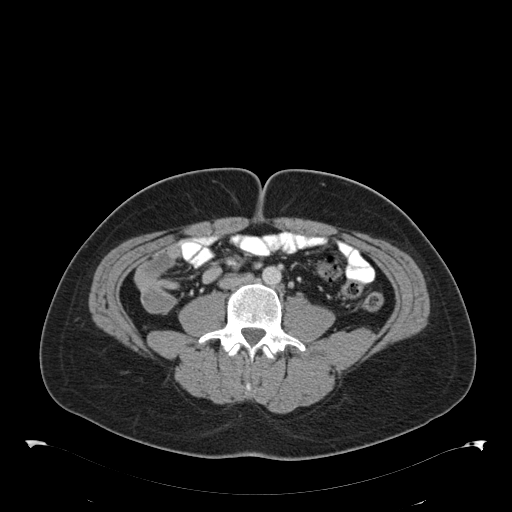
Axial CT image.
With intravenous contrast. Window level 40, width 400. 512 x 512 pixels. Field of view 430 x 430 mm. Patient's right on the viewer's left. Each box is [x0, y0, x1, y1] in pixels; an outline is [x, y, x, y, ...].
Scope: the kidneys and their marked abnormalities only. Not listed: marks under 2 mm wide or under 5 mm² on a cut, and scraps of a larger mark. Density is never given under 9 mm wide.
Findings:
No kidney is on this slice, which lies roughly 3 cm below the level of the kidneys.